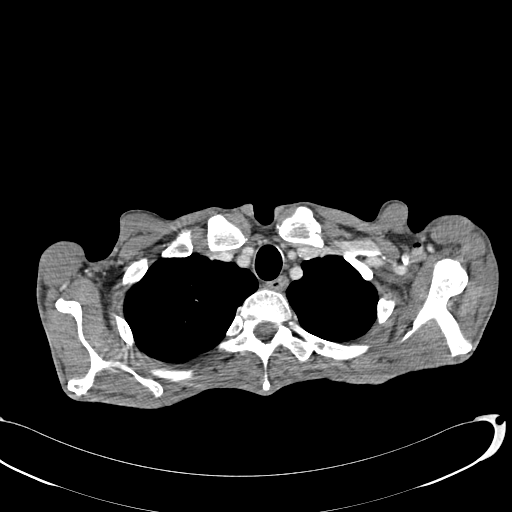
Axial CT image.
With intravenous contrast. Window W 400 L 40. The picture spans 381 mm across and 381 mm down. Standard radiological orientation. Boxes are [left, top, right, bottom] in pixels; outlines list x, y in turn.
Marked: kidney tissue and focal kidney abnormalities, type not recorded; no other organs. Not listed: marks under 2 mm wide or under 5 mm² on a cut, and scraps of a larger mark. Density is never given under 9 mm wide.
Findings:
The slice lies above the level of the kidney, by roughly 30 cm; no kidney tissue is cut.